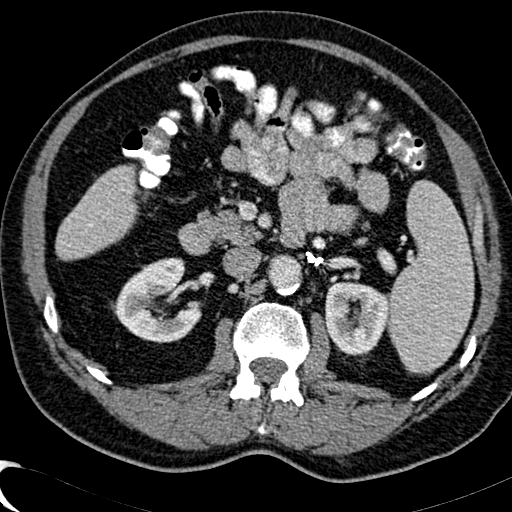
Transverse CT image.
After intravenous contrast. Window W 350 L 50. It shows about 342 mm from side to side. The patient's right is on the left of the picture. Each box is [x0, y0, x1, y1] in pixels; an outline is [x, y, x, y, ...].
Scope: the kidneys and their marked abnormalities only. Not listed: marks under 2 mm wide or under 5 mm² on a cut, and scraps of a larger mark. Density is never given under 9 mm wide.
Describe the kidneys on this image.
Right kidney tissue: outline [165, 259, 180, 259, 185, 267, 183, 277, 175, 287, 174, 292, 169, 293, 168, 295, 155, 296, 154, 298, 152, 298, 148, 303, 147, 309, 150, 310, 152, 316, 157, 317, 158, 319, 173, 319, 180, 311, 186, 310, 189, 307, 189, 304, 191, 304, 192, 302, 199, 302, 199, 306, 201, 307, 201, 316, 199, 317, 198, 322, 195, 324, 195, 326, 184, 337, 179, 338, 178, 340, 173, 340, 171, 342, 153, 342, 150, 340, 145, 340, 144, 338, 138, 337, 137, 335, 133, 334, 118, 319, 117, 312, 115, 311, 115, 305, 117, 304, 117, 299, 120, 295, 121, 290, 130, 278, 138, 274, 145, 266, 152, 265, 153, 263]. Left kidney tissue: outline [347, 282, 350, 284, 357, 284, 365, 287, 370, 287, 374, 290, 375, 289, 381, 294, 384, 295, 388, 303, 388, 316, 384, 325, 383, 332, 377, 344, 371, 350, 365, 352, 367, 353, 353, 355, 344, 352, 335, 344, 330, 336, 329, 331, 327, 330, 325, 304, 328, 290, 335, 284, 345, 284], at the level of its upper third.
No focal lesion is recorded in either kidney on this cut.